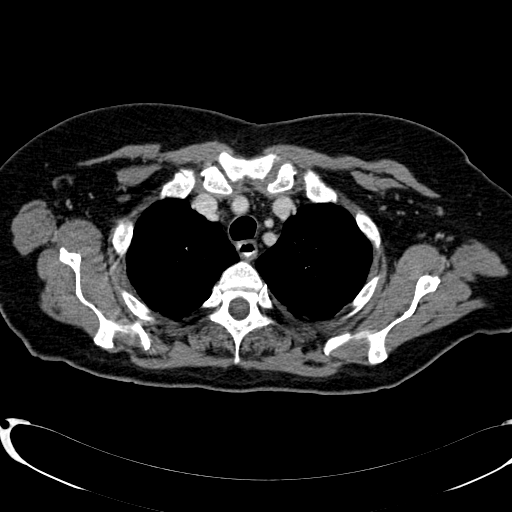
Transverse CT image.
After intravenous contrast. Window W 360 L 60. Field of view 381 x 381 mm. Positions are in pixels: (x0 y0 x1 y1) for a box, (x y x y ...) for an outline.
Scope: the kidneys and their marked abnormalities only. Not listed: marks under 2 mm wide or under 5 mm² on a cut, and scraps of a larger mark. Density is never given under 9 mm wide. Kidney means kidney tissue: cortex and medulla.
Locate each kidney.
No kidney is on this slice, which lies roughly 22 cm above the level of the kidneys.
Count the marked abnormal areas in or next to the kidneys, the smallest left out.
None.